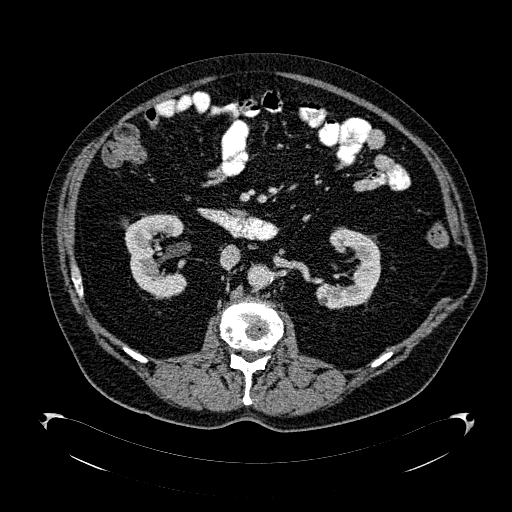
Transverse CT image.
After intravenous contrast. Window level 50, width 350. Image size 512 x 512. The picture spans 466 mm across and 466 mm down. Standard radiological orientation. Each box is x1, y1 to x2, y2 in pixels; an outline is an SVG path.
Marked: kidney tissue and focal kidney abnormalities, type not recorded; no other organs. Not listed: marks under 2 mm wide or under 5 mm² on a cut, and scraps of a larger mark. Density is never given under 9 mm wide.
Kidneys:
Right kidney tissue: outline M151 214H171L178 217L183 224V232L179 237L171 236L166 232H157L150 240V245L154 249L153 257L158 261V273L163 277L166 275L179 274L183 276L187 281V286L182 293L175 296L164 298L154 297L148 291L137 284L132 274L130 265L131 254L125 242L126 230L137 220Z. Left kidney tissue: outline M338 229H349L360 233L369 238L376 245L380 253L381 274L373 294L366 302L361 305L348 306L343 308L324 307L328 301V299L326 297H323L317 300V290L324 284L340 289L348 287L353 282L355 276L354 275L360 266L359 255L354 249L347 246L334 247L330 244V238L332 234Z.
9 x 7 mm focal abnormality of the left kidney, posteromedial part, at x1=318 y1=296 x2=329 y2=306.
The right kidney shows no marked focal abnormality here.